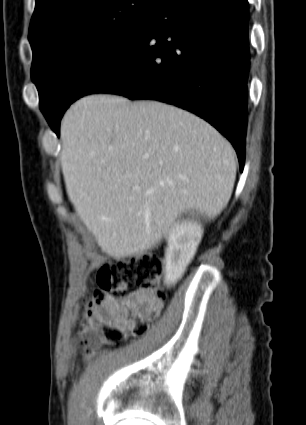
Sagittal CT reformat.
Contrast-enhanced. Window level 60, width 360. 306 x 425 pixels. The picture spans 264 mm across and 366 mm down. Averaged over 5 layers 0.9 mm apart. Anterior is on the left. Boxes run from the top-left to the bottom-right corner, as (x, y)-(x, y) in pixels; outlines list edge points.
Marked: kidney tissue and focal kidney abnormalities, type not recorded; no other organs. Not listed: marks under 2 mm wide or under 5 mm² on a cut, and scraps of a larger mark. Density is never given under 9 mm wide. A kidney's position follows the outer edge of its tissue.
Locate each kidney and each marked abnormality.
Right kidney (162, 218)-(204, 288).